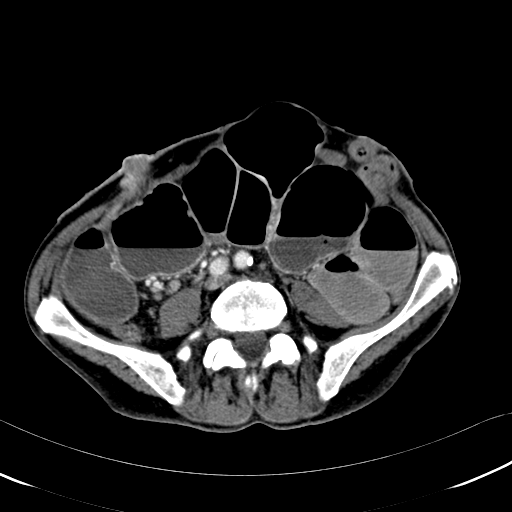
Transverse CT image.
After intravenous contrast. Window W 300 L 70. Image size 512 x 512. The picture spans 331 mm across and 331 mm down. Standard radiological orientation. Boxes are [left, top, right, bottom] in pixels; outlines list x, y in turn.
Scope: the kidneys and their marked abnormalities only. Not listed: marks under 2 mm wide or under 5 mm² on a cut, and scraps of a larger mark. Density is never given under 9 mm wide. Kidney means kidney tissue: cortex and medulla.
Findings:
The slice lies below the level of the kidneys, by about 7 cm; no kidney tissue is cut.